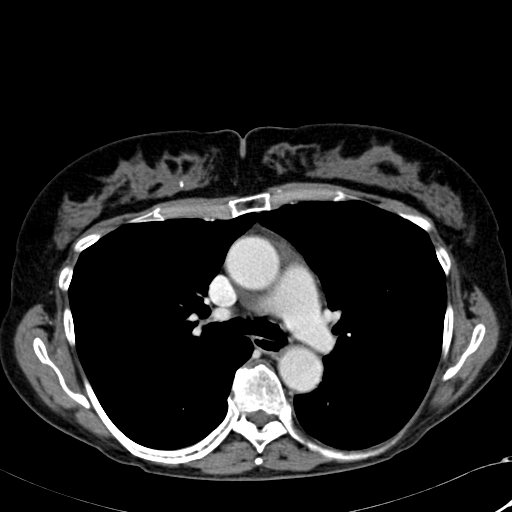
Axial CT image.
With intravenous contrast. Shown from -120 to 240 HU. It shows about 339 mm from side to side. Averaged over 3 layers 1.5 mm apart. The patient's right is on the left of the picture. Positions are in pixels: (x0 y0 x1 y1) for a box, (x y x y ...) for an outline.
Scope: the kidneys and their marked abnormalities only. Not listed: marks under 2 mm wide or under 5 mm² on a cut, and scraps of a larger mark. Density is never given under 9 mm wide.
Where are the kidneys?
The slice lies above the level of the kidney, by roughly 15 cm; no kidney tissue is cut.
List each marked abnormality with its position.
None.